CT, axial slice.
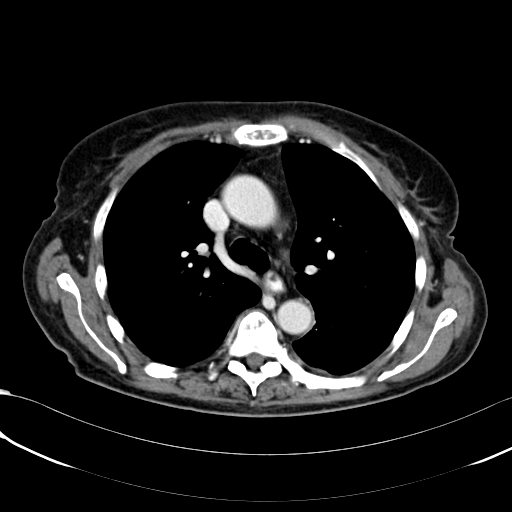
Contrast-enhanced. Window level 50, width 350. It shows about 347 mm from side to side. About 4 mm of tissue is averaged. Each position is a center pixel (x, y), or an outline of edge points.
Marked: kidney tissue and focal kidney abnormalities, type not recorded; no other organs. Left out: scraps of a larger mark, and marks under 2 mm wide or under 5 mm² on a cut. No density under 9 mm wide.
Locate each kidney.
No kidney is on this slice, which lies about 14 cm above the level of the kidneys.
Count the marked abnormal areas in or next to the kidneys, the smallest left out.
None.